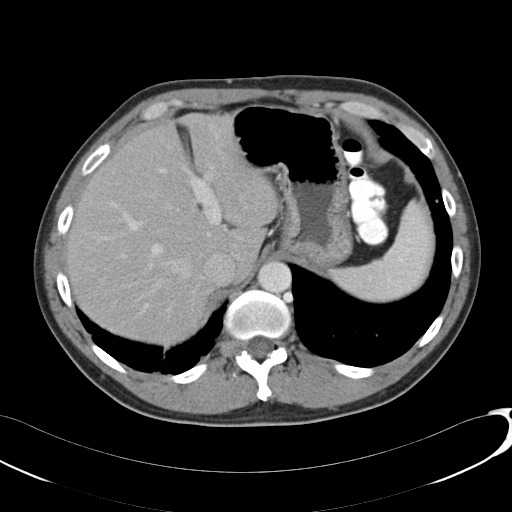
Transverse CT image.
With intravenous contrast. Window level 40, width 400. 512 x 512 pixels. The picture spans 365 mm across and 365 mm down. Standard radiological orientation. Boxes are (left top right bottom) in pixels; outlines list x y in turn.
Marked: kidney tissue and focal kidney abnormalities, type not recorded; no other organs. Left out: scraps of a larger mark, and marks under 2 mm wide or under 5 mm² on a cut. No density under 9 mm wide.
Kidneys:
No kidney is on this slice, which lies less than 3 cm above the level of the kidneys.